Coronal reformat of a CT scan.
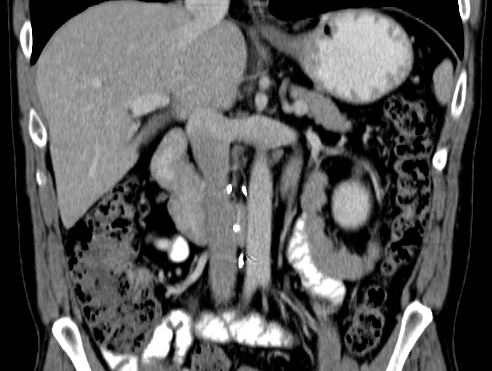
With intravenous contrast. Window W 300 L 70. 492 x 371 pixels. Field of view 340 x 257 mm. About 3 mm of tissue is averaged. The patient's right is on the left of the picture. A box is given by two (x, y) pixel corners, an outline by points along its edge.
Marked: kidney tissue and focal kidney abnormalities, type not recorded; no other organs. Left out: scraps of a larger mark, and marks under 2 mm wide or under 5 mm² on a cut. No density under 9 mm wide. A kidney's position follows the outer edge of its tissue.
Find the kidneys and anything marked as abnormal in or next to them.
The right kidney is not seen on this cut. The left renal parenchyma is at (329, 180)-(371, 230).
The left kidney shows no marked abnormality here.